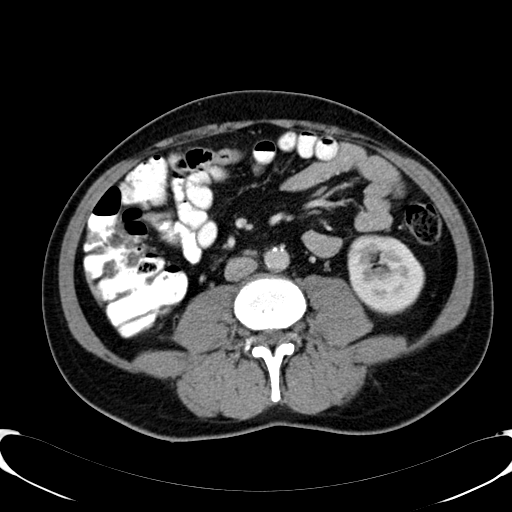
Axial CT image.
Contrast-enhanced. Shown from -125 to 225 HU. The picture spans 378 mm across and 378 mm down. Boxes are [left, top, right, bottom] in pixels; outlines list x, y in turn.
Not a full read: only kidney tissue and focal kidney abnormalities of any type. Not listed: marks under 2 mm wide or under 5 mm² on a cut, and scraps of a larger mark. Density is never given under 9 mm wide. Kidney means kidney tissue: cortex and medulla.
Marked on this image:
The right kidney is absent. Left kidney tissue: outline [364, 236, 390, 237, 402, 242, 413, 253, 413, 255, 416, 257, 416, 259, 423, 267, 423, 287, 421, 288, 419, 295, 414, 300, 412, 305, 406, 307, 401, 312, 382, 313, 372, 309, 356, 295, 354, 288, 352, 287, 351, 279, 349, 278, 348, 268, 349, 251, 351, 250, 352, 244, 359, 237], at the level of its lower third.
- Lesion of the left kidney, at [368, 252, 379, 262]; only its edge is cut here.